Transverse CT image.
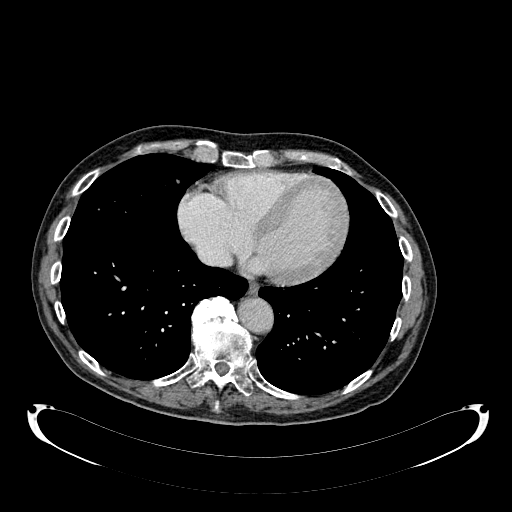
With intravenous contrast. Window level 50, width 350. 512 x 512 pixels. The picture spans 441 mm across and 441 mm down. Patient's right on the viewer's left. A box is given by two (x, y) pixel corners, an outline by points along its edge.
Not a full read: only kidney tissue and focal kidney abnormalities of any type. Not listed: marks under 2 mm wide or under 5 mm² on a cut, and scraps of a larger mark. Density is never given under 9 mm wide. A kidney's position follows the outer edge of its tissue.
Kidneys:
This slice is about 6 cm above the level of the kidneys and shows no kidney.